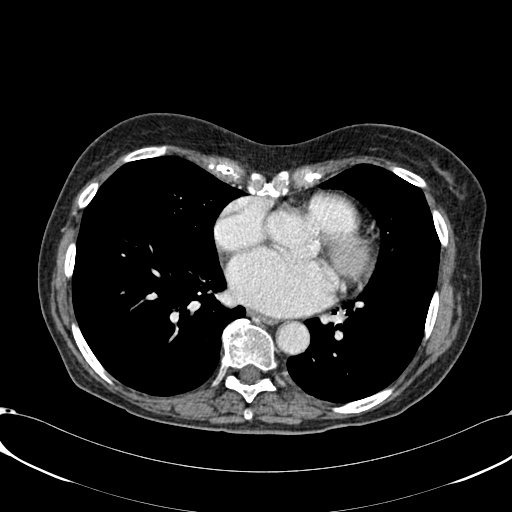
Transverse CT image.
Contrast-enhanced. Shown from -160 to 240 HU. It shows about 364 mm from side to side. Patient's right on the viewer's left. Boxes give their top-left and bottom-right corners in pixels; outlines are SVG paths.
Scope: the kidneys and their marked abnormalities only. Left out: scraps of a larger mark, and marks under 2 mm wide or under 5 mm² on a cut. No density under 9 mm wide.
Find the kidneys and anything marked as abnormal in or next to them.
This slice is about 12 cm above the level of the kidneys and shows no kidney.